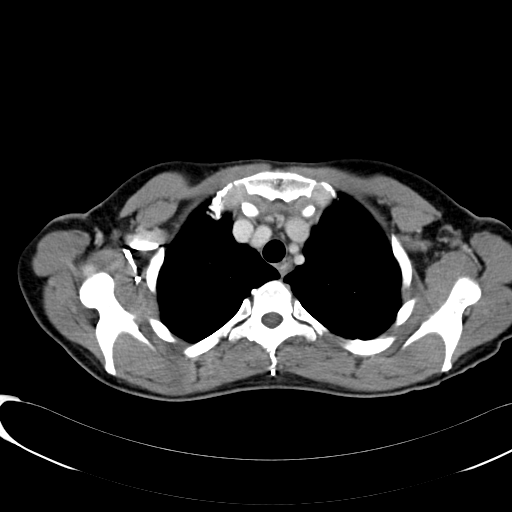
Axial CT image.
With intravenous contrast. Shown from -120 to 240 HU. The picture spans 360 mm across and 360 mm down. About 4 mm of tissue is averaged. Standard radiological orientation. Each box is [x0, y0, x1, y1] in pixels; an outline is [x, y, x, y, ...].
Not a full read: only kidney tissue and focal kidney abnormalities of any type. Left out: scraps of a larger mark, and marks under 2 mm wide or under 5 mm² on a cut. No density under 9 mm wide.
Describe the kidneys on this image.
The slice lies above the level of the kidneys, by roughly 21 cm; no kidney tissue is cut.